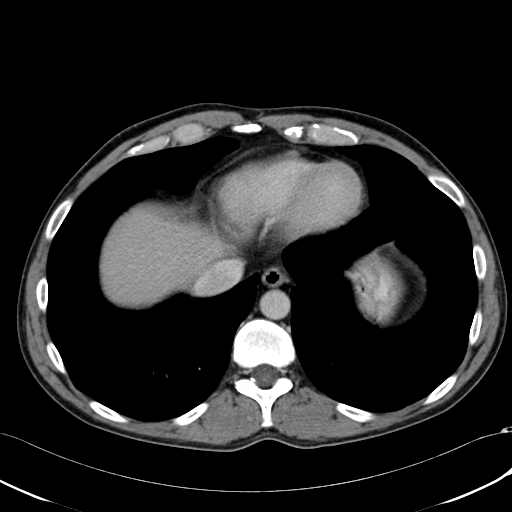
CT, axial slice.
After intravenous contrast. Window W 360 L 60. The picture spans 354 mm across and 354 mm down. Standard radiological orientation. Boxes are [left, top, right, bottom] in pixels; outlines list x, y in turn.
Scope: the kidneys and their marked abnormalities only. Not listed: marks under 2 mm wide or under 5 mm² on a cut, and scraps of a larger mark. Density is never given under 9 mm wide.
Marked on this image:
No kidney is on this slice, which lies roughly 6 cm above the level of the kidneys.